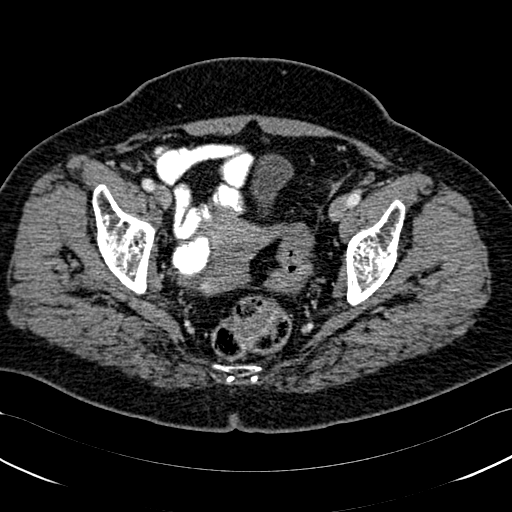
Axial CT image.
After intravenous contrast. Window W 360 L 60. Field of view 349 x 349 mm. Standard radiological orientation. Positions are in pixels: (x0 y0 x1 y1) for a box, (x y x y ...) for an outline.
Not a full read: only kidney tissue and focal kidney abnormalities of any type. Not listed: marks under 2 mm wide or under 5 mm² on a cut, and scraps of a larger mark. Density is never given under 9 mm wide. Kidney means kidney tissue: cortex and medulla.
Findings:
The slice lies below the level of the kidneys, by roughly 13 cm; no kidney tissue is cut.